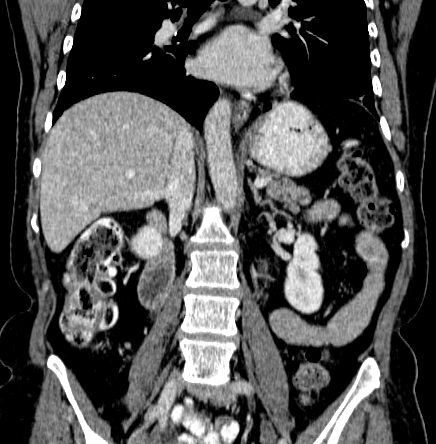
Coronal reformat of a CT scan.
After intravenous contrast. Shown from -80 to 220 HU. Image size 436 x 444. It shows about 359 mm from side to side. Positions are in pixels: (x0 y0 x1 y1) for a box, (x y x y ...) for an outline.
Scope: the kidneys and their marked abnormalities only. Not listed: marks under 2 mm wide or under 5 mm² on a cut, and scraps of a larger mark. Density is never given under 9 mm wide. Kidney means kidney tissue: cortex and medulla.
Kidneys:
Right kidney tissue: (129 225 164 260). Left kidney (283 231 325 317).
No focal abnormality is recorded in either kidney on this cut.